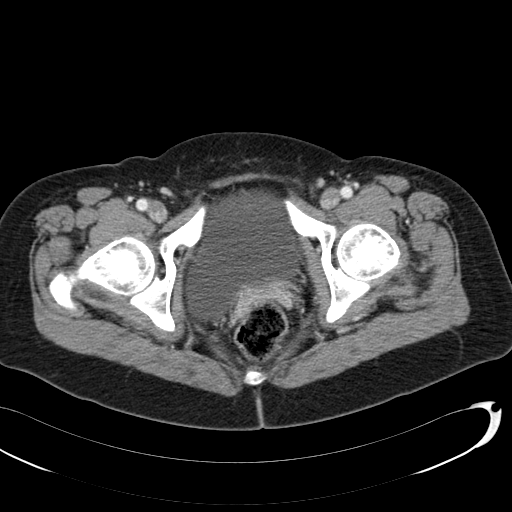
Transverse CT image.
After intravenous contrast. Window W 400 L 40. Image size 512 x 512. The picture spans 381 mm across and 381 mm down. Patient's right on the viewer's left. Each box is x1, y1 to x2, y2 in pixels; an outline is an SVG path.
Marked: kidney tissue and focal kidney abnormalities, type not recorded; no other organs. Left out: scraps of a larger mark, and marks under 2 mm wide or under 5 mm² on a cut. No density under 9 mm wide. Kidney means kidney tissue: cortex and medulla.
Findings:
No kidney is on this slice, which lies roughly 15 cm below the level of the kidneys.